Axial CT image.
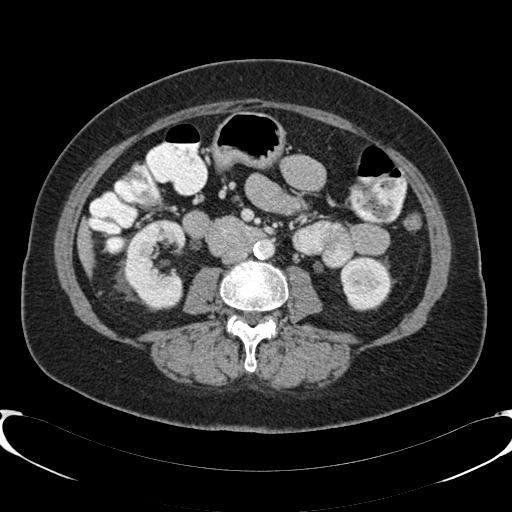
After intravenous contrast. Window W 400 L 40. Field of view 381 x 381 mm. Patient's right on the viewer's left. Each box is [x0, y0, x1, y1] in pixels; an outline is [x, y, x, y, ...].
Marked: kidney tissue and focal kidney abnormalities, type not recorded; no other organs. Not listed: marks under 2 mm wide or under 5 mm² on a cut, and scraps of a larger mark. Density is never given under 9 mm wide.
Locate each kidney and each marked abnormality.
Right kidney tissue: outline [160, 220, 168, 220, 169, 222, 176, 223, 183, 231, 185, 237, 183, 253, 180, 255, 177, 254, 177, 247, 166, 241, 158, 242, 152, 255, 153, 268, 159, 270, 160, 275, 168, 275, 171, 273, 172, 269, 176, 269, 177, 276, 180, 278, 181, 296, 179, 301, 171, 308, 153, 308, 152, 306, 146, 304, 142, 300, 140, 294, 138, 293, 136, 287, 133, 282, 131, 287, 131, 284, 128, 279, 127, 270, 126, 276, 126, 259, 128, 258, 128, 250, 133, 238, 142, 228, 148, 226, 149, 224, 159, 222]. Left kidney tissue: outline [356, 258, 374, 259, 375, 261, 379, 262, 381, 265, 386, 267, 388, 274, 390, 275, 390, 292, 388, 293, 386, 298, 375, 308, 356, 309, 354, 306, 349, 304, 347, 295, 344, 293, 343, 282, 341, 281, 341, 271, 353, 259]; the slice crosses its lower pole.
Focal abnormality of the right kidney, at [158, 227, 165, 236]; under 5 mm on this cut.
The left kidney shows no marked focal abnormality here.